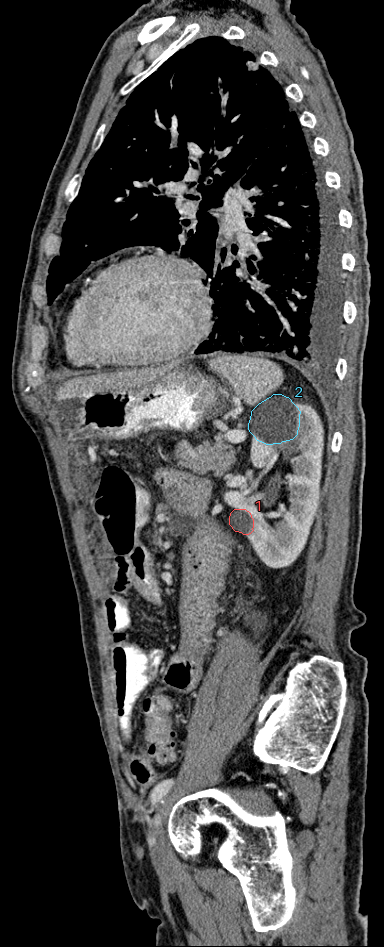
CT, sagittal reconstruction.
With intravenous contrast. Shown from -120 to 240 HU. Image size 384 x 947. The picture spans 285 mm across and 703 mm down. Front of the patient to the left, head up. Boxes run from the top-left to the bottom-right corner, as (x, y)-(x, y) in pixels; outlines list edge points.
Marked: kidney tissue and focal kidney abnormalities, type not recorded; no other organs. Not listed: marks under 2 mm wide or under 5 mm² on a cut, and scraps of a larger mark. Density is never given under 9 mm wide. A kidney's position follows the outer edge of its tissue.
Left kidney tissue: outline (291, 401) (311, 407) (316, 410) (318, 412) (320, 421) (325, 432) (322, 458) (322, 477) (320, 479) (320, 497) (315, 519) (309, 531) (307, 543) (304, 546) (300, 555) (295, 562) (289, 566) (283, 567) (281, 569) (273, 569) (264, 564) (258, 557) (251, 545) (251, 542) (245, 533) (251, 531) (252, 521) (250, 514) (267, 516) (271, 515) (281, 508) (285, 510) (289, 508) (288, 476) (293, 471) (293, 470) (289, 466) (289, 461) (298, 452) (298, 451) (295, 449) (278, 449) (277, 452) (279, 455) (273, 467) (268, 470) (263, 468) (258, 469) (250, 461) (250, 449) (252, 443) (251, 433) (260, 440) (267, 443) (280, 442) (282, 440) (293, 437) (296, 433) (298, 426) (299, 413).
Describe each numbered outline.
1. Abnormality of the left kidney, anterior lower pole, 19 x 15 mm, attenuation near 15 HU, near water density, hypodense to the adjacent parenchyma (115 HU).
2. The left kidney has an abnormality of 38 x 34 mm, anterior upper pole, about 5 HU inside, near water density.